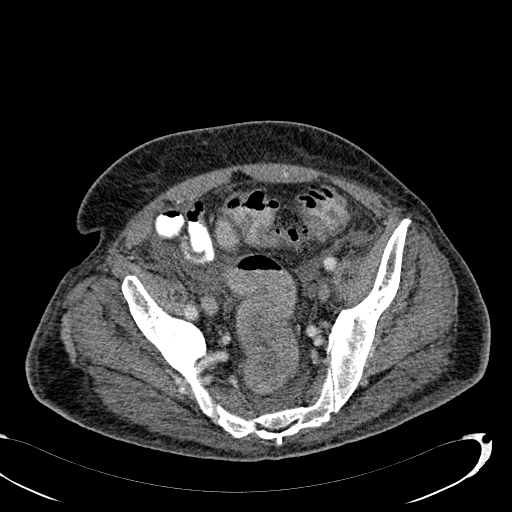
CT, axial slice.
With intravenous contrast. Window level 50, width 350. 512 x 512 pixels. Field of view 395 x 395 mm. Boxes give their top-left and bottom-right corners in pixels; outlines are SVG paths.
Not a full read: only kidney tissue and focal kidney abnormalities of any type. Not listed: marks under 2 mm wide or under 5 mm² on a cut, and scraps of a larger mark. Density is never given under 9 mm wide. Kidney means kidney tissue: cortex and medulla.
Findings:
This slice is roughly 7 cm below the level of the kidneys and shows no kidney.